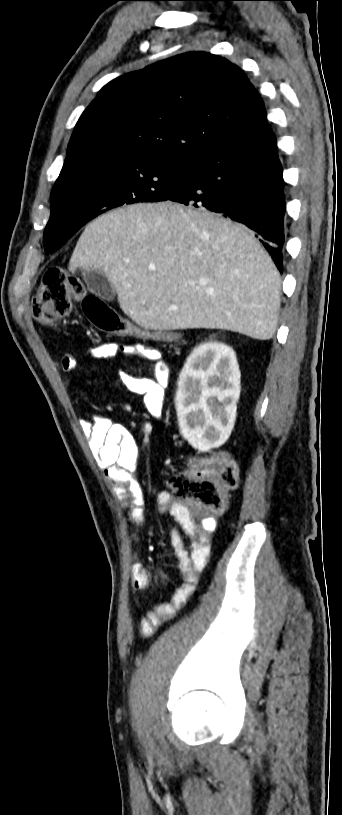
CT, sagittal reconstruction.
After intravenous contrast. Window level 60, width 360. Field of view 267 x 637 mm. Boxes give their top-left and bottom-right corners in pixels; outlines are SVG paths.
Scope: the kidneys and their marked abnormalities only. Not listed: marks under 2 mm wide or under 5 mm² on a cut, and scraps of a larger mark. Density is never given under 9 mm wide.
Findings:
Right kidney x1=173 y1=339 x2=244 y2=454.
No focal abnormality is marked in the right kidney on this image.